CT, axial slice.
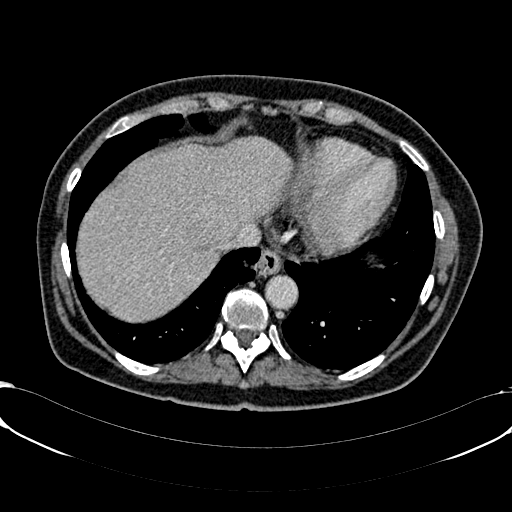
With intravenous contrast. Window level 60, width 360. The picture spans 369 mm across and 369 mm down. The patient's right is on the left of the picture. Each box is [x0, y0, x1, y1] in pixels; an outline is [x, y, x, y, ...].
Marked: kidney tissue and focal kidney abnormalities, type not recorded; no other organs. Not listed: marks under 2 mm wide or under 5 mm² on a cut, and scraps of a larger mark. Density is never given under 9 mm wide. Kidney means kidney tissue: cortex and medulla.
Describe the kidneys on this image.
This slice is about 5 cm above the level of the kidneys and shows no kidney.